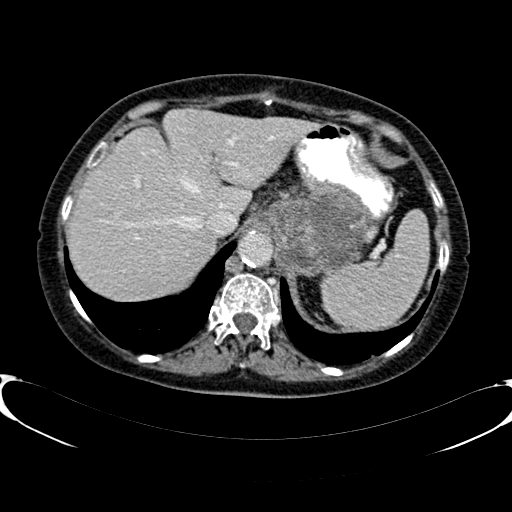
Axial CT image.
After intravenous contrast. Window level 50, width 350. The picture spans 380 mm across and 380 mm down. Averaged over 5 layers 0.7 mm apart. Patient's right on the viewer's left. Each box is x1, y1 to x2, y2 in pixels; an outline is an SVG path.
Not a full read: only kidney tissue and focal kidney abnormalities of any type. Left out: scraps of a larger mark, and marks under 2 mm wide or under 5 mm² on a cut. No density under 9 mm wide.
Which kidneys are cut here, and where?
No kidney is on this slice, which lies about 6 cm above the level of the kidney.
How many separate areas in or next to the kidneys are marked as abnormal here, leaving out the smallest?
None.